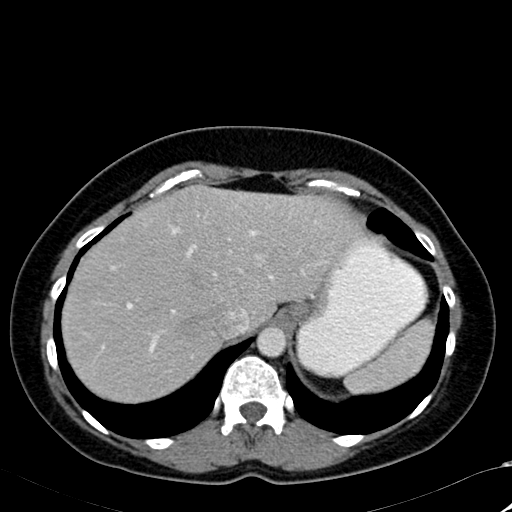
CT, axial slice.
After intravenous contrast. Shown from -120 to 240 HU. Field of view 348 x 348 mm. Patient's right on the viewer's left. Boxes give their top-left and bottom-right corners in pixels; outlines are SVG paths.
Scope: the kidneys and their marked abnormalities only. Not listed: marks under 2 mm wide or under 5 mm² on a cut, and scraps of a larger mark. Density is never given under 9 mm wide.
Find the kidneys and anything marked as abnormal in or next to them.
This slice is less than 3 cm above the level of the kidneys and shows no kidney.